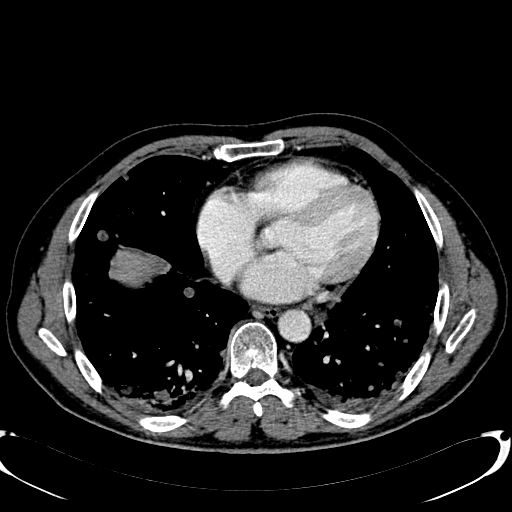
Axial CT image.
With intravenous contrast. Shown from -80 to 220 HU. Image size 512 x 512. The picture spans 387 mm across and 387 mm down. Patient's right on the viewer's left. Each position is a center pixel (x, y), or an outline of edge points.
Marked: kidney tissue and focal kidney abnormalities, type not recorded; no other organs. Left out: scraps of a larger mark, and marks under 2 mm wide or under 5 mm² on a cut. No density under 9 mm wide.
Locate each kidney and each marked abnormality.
This slice is roughly 9 cm above the level of the kidney and shows no kidney.